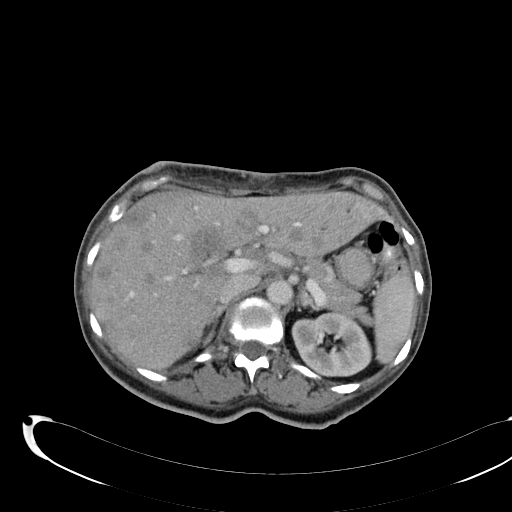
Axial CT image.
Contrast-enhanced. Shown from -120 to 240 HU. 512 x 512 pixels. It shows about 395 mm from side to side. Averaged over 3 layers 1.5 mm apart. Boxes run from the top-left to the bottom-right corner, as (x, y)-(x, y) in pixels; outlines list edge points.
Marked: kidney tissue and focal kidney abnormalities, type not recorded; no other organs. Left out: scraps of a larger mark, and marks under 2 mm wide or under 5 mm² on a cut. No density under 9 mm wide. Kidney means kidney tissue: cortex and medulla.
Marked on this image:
The right kidney is not seen on this cut. The left renal parenchyma is at (290, 309)-(374, 378).
No focal abnormality is marked in the left kidney on this image.